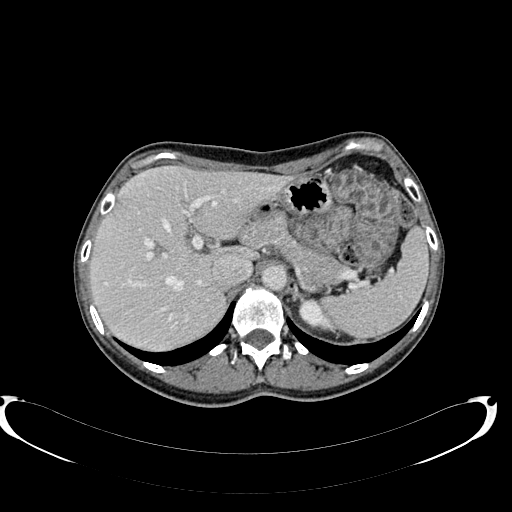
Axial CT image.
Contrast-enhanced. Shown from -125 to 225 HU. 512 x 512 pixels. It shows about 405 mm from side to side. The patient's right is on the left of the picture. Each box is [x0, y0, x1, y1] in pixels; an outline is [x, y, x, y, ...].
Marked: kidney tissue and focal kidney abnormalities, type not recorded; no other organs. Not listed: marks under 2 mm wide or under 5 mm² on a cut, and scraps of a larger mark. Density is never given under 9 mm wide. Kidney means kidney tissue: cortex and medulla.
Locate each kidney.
The right kidney is not seen on this cut. The left renal parenchyma is at [299, 299, 330, 330], cut through its upper third.
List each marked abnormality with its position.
No lesion is recorded in the left kidney on this cut.